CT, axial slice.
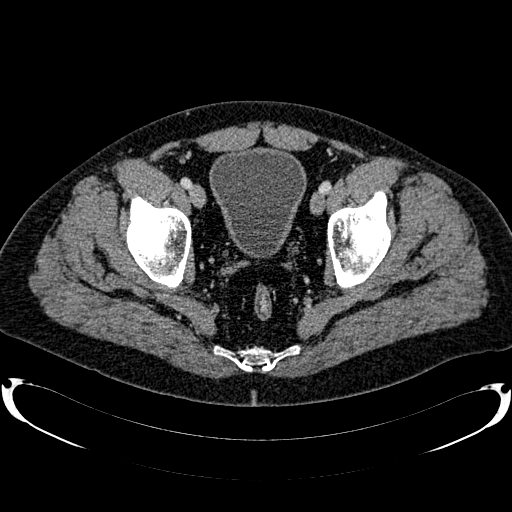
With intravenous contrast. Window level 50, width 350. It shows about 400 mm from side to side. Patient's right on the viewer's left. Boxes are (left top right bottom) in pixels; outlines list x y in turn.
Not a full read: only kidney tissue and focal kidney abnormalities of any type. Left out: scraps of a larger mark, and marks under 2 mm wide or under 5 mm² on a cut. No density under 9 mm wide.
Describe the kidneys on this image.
No kidney is on this slice, which lies roughly 16 cm below the level of the kidneys.